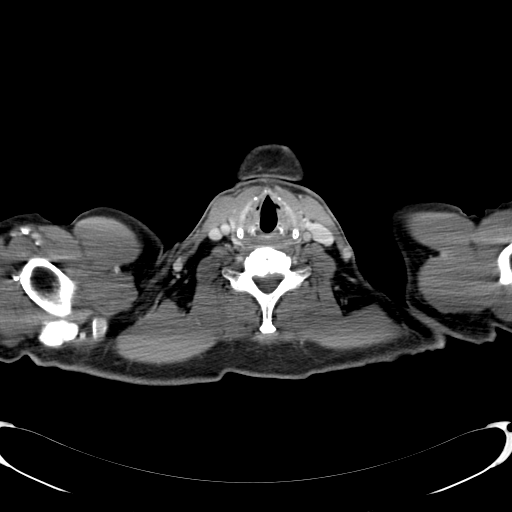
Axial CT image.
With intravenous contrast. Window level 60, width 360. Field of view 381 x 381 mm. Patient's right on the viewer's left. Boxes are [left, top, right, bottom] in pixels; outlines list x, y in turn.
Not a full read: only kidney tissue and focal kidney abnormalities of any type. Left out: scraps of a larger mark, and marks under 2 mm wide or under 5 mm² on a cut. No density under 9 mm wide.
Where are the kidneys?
This slice is about 31 cm above the level of the kidneys and shows no kidney.
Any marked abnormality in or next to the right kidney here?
No.
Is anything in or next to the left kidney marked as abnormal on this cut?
No.